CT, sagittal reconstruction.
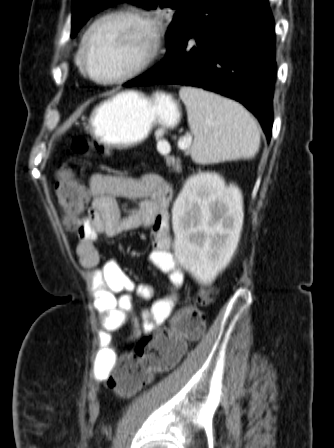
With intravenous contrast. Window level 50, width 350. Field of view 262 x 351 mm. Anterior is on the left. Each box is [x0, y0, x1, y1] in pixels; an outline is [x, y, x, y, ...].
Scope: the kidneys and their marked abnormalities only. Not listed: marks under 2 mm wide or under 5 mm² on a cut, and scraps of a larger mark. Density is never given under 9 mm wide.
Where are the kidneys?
The left renal parenchyma is at [170, 170, 246, 286].
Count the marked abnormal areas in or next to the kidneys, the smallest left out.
None.
No lesion is recorded in the left kidney on this cut.